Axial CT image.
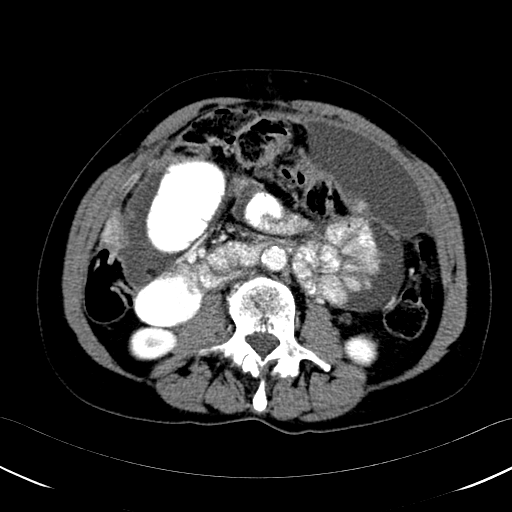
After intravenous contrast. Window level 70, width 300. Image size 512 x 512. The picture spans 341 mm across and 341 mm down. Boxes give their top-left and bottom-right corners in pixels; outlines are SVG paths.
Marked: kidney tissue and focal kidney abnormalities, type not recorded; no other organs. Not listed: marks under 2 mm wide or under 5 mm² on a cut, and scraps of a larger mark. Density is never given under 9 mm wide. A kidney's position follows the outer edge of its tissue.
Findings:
Right kidney tissue: x1=128 y1=326 x2=178 y2=361, at the level of its lower pole. The left renal parenchyma is at x1=343 y1=334 x2=379 y2=367; the slice crosses its lower pole.
No focal abnormality is marked in either kidney on this image.